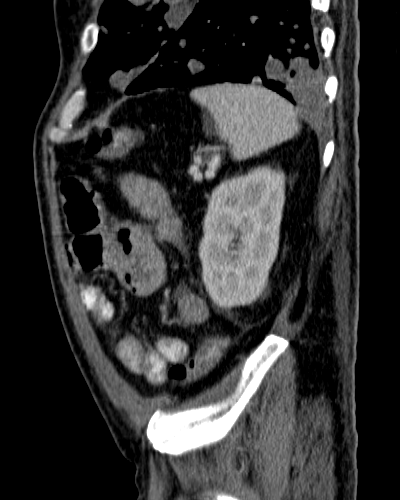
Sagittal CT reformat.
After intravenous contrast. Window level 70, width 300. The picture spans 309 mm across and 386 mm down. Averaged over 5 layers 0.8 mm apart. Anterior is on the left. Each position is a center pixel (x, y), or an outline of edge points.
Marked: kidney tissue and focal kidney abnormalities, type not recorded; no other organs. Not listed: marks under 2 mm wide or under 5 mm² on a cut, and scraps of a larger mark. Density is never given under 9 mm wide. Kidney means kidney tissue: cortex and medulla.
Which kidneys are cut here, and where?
Left kidney tissue: outline (259, 167) (270, 167) (273, 169) (279, 169) (284, 173) (286, 178) (285, 202) (280, 226) (280, 241) (277, 257) (270, 271) (267, 286) (254, 303) (246, 306) (238, 306) (231, 309) (223, 309) (210, 299) (202, 279) (202, 265) (199, 256) (199, 247) (204, 233) (203, 225) (207, 207) (213, 191) (221, 183) (232, 178) (244, 175) (253, 169).
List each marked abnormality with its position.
No abnormality is recorded in the left kidney on this cut.